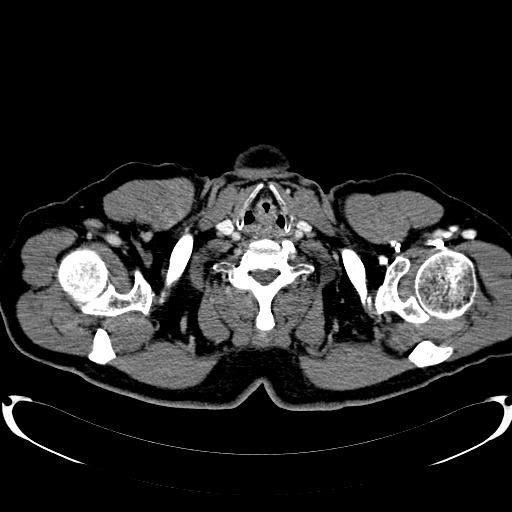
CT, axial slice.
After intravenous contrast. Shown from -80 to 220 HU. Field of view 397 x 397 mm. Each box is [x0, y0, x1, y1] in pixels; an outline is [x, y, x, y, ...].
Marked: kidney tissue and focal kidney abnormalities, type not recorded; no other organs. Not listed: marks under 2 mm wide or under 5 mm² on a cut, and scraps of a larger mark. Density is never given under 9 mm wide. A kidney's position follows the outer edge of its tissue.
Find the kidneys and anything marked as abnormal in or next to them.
This slice is about 30 cm above the level of the kidneys and shows no kidney.